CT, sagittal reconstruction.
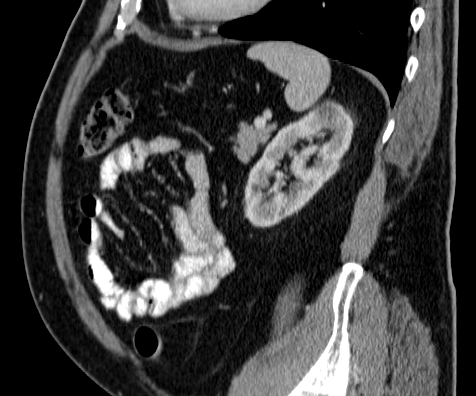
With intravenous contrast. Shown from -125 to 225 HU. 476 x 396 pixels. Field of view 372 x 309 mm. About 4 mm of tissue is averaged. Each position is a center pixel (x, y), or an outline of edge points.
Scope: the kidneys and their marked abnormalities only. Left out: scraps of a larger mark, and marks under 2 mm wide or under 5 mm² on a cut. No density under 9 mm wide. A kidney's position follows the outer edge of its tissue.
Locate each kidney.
Left kidney tissue: outline (333, 104) (337, 104) (342, 107) (354, 122) (354, 128) (348, 150) (340, 161) (335, 174) (329, 179) (305, 207) (295, 215) (292, 215) (287, 219) (284, 219) (273, 227) (259, 228) (253, 226) (251, 222) (247, 219) (245, 214) (245, 190) (247, 181) (253, 167) (261, 158) (266, 147) (271, 143) (284, 127) (295, 121) (311, 108) (317, 108) (315, 111) (315, 116) (321, 121) (333, 117) (337, 111).
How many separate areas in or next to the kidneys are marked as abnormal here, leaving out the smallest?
Two.
7 x 6 mm focal abnormality of the left kidney, anterior lower pole, at center (255, 188).
18 x 14 mm focal abnormality of the left kidney, upper pole, outline (322, 103) (331, 103) (334, 105) (337, 109) (337, 112) (333, 118) (325, 121) (319, 121) (315, 118) (314, 110) (317, 109); attenuation near 35 HU, darker than the nearby kidney tissue (about 85 HU).